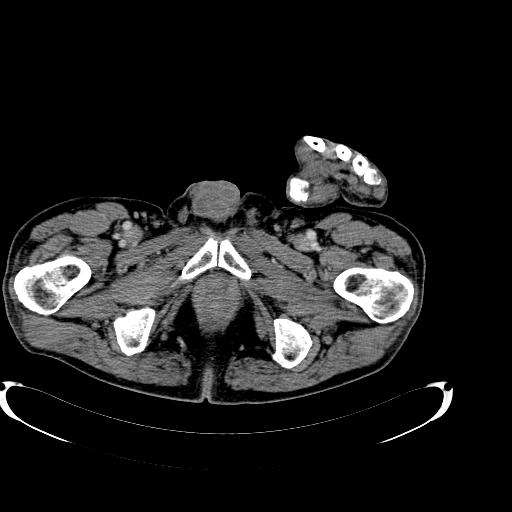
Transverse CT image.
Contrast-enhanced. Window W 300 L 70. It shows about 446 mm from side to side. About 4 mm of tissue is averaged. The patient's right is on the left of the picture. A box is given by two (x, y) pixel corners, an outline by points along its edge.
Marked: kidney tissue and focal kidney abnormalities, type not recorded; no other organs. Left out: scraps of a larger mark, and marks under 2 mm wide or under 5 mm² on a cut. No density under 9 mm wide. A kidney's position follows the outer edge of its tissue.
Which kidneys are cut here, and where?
The slice lies below the level of the kidneys, by roughly 20 cm; no kidney tissue is cut.
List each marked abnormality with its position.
None.